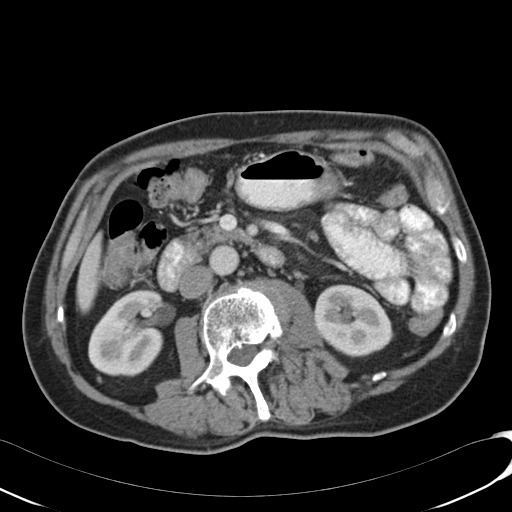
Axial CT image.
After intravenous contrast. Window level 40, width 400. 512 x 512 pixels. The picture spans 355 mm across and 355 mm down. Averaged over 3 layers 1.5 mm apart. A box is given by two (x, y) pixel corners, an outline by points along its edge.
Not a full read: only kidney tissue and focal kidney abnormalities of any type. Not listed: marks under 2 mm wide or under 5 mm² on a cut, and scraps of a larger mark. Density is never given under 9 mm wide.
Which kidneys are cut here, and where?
Right kidney tissue: (86, 290)-(164, 376), cut through its middle third. The left renal parenchyma is at (313, 283)-(393, 357).
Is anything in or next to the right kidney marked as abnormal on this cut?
No. No lesion is recorded in the right kidney on this cut.
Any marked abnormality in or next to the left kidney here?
No. No lesion is recorded in the left kidney on this cut.